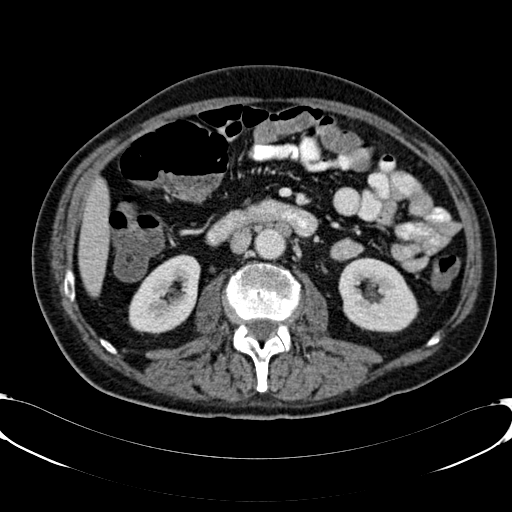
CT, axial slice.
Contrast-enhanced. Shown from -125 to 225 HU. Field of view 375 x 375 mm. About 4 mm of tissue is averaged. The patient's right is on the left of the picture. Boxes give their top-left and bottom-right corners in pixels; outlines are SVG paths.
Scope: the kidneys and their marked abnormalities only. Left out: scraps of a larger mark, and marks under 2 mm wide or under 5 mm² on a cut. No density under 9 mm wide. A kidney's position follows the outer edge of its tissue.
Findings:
The right renal parenchyma is at x1=127 y1=254 x2=203 y2=335. Left kidney x1=337 y1=256 x2=420 y2=334.
No focal lesion is recorded in either kidney on this cut.